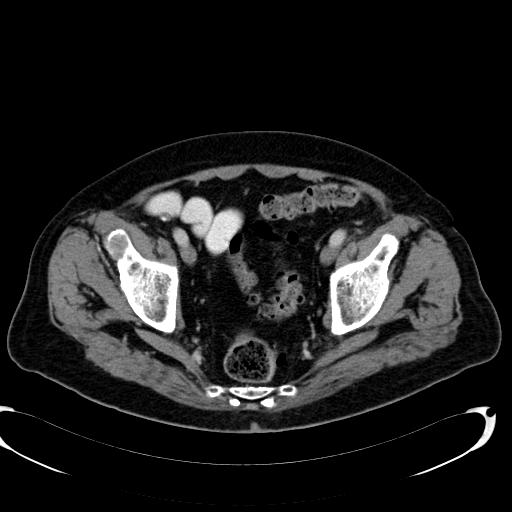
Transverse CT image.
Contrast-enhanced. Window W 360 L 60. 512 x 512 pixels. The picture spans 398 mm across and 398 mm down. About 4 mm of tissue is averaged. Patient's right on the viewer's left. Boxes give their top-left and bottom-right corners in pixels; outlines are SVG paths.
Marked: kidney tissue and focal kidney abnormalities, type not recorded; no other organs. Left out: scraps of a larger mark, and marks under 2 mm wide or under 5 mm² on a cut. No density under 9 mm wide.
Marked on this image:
No kidney is on this slice, which lies roughly 15 cm below the level of the kidneys.